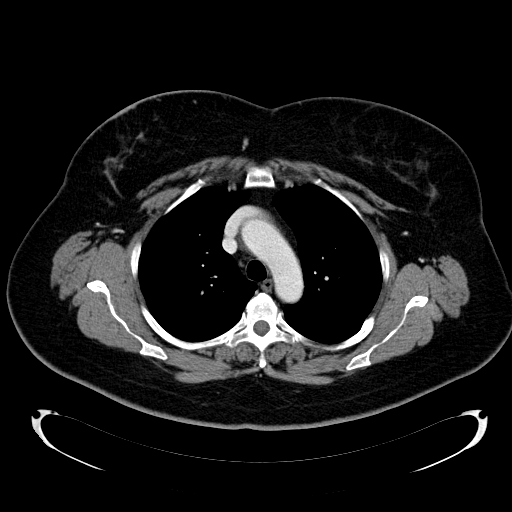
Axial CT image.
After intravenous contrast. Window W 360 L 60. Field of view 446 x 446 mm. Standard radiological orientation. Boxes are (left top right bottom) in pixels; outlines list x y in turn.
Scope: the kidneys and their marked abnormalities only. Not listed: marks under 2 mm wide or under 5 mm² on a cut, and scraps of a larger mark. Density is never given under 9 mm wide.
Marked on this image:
No kidney is on this slice, which lies about 20 cm above the level of the kidneys.